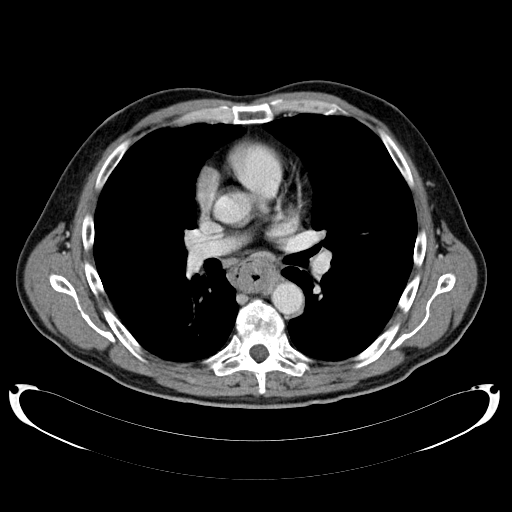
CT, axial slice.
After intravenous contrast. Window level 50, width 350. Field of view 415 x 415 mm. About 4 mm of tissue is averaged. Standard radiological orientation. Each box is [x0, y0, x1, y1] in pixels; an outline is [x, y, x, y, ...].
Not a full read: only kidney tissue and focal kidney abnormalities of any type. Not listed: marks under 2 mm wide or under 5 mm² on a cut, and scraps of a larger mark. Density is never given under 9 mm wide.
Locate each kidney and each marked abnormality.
The slice lies above the level of the kidneys, by about 13 cm; no kidney tissue is cut.